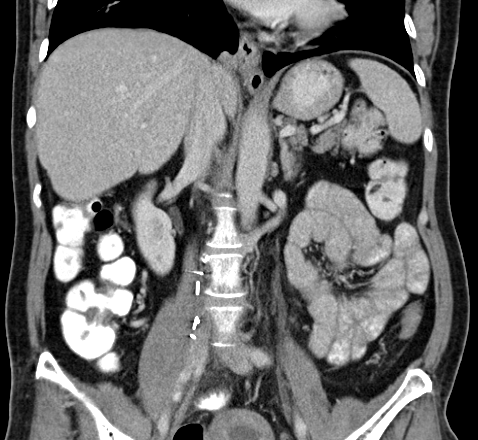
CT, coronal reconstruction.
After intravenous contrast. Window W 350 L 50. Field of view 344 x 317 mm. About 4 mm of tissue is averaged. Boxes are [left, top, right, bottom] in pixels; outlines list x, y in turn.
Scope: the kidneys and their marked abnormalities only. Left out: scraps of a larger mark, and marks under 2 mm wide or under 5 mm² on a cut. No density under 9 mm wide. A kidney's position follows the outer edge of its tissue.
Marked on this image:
Right kidney tissue: [131, 185, 177, 276]. The left kidney is not seen on this cut.